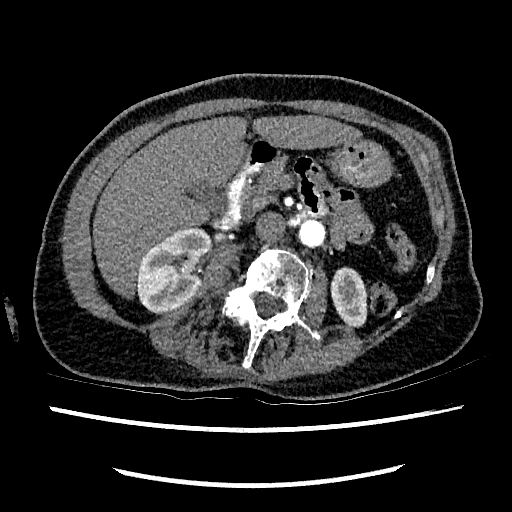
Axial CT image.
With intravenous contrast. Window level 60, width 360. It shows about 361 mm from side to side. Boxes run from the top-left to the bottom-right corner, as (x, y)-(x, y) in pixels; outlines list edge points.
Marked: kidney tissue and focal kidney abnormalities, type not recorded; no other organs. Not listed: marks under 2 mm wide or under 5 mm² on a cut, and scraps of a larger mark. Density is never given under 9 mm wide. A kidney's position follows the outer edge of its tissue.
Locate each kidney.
The right renal parenchyma is at (136, 226)-(214, 315); the slice crosses its mid portion. Left kidney tissue: (330, 267)-(368, 327), cut through its lower pole.
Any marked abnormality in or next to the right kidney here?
No. No focal lesion is recorded in the right kidney on this cut.
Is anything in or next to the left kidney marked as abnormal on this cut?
No. No focal abnormality is marked in the left kidney on this image.